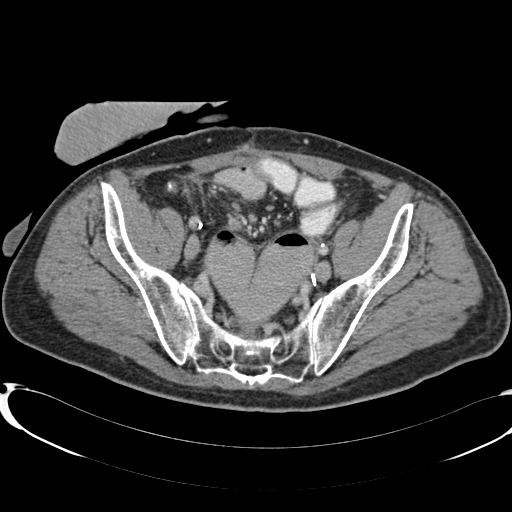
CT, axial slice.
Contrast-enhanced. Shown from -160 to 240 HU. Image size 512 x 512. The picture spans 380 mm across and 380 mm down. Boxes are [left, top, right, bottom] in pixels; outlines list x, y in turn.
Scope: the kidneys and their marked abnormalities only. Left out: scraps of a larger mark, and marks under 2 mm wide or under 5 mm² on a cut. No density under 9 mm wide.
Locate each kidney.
This slice is about 8 cm below the level of the kidney and shows no kidney.
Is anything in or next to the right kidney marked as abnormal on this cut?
No.
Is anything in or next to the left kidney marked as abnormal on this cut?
No.